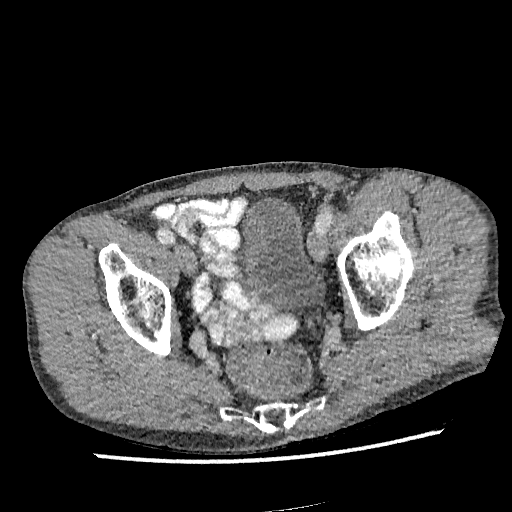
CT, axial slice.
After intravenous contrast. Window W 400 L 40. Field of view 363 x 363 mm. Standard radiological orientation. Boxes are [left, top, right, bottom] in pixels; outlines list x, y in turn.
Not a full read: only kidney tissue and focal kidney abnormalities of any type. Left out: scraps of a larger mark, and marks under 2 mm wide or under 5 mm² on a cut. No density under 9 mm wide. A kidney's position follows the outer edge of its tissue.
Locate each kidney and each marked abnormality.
This slice is about 12 cm below the level of the kidneys and shows no kidney.